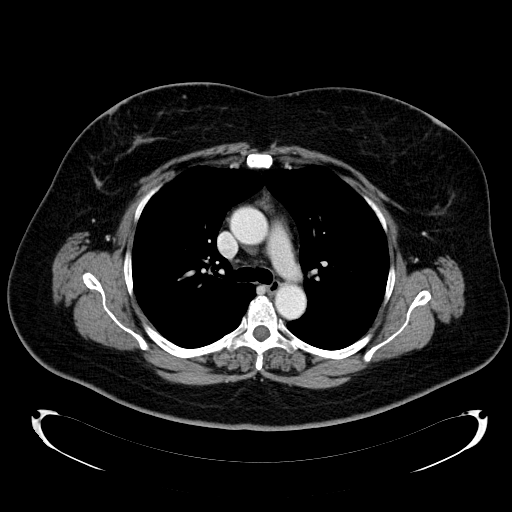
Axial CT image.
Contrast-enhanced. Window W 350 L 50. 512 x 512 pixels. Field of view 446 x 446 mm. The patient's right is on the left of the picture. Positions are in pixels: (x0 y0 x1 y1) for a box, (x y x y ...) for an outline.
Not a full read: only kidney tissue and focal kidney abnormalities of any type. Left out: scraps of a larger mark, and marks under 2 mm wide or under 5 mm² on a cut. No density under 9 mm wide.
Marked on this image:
The slice lies above the level of the kidneys, by roughly 18 cm; no kidney tissue is cut.